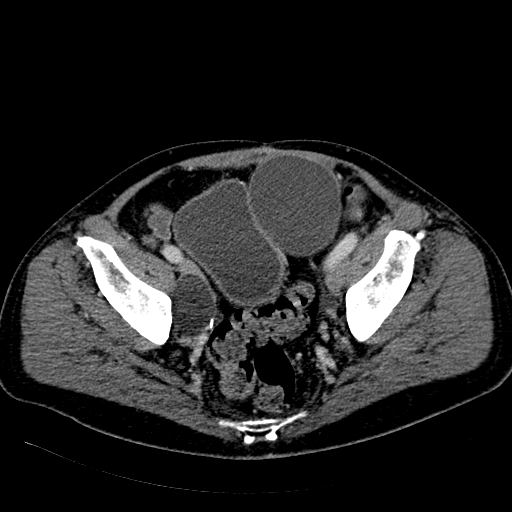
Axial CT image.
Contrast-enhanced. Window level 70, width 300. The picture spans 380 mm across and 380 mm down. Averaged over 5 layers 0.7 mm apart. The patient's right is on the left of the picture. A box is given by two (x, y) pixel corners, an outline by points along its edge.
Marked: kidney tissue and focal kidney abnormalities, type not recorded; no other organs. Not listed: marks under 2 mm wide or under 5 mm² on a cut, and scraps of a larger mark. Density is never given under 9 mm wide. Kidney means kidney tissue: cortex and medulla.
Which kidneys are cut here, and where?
The slice lies below the level of the kidneys, by roughly 11 cm; no kidney tissue is cut.
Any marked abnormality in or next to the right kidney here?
No.
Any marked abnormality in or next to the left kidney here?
No.